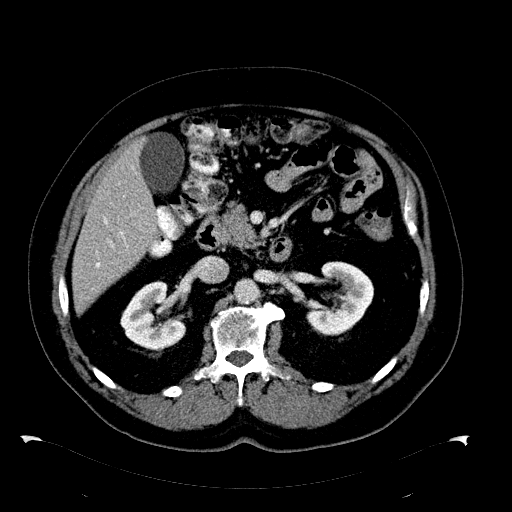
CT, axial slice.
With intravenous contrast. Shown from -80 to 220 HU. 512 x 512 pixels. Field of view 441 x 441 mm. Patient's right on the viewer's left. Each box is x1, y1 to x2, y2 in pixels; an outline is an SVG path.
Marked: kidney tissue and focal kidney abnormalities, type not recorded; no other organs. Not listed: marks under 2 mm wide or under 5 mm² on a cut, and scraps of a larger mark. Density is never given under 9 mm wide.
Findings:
The right renal parenchyma is at x1=119 y1=280 x2=188 y2=351, at the level of its mid portion. The left renal parenchyma is at x1=306 y1=259 x2=376 y2=336, at the level of its mid portion.
No lesion is recorded in either kidney on this cut.